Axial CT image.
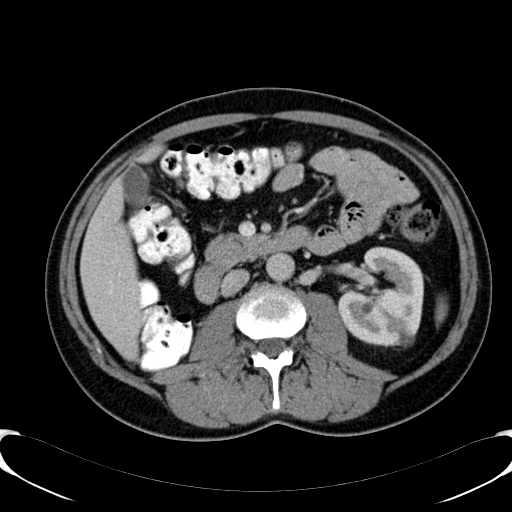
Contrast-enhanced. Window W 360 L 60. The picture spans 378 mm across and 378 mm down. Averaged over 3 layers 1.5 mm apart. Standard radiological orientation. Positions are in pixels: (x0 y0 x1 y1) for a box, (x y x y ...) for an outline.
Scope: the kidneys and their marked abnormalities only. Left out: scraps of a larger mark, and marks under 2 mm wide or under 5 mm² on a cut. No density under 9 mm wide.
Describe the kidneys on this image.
The right renal fossa holds no kidney. Left kidney tissue: outline (376 247 389 248 404 253 418 265 423 277 423 305 419 328 417 330 416 335 405 333 402 329 400 330 397 333 399 338 396 343 396 346 383 346 367 343 357 338 349 331 343 321 338 305 340 297 344 293 347 293 349 291 364 295 370 301 374 303 382 296 383 291 391 288 394 285 394 283 384 273 373 273 365 263 366 253 370 249), at the level of its middle third.
The left kidney has a lesion of 1.5 x 1.4 cm, posterior part, at (395 328 416 348); mean about 20 HU, darker than the nearby kidney tissue (about 110 HU).